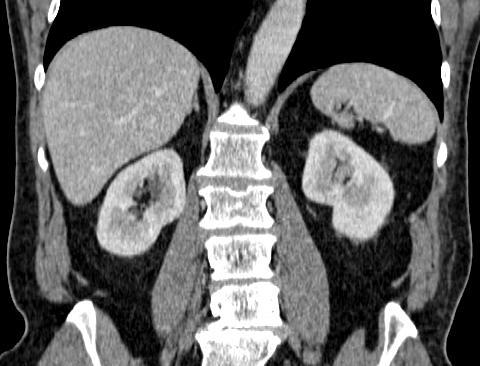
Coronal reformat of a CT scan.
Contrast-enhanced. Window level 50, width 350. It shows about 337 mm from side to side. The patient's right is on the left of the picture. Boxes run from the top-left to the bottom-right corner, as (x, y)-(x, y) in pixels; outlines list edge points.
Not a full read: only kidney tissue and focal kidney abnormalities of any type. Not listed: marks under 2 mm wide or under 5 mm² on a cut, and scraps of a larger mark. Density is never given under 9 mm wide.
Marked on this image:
The right renal parenchyma is at (94, 146)-(188, 259). Left kidney tissue: (301, 128)-(396, 244).
No focal abnormality is marked in either kidney on this image.